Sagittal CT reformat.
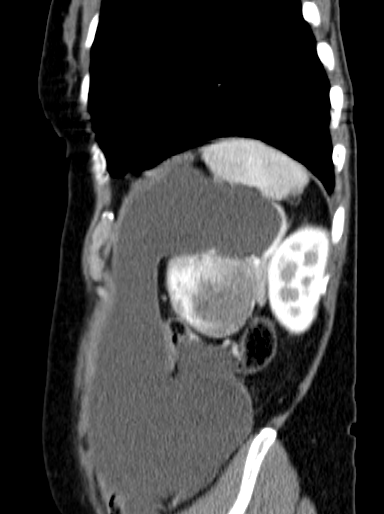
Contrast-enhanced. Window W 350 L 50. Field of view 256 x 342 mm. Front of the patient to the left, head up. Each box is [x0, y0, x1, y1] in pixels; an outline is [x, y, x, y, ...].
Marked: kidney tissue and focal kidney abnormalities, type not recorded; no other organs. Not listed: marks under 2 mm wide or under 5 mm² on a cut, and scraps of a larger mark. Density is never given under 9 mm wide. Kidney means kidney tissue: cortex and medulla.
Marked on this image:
Left kidney [266, 225, 329, 335].
No lesion is recorded in the left kidney on this cut.